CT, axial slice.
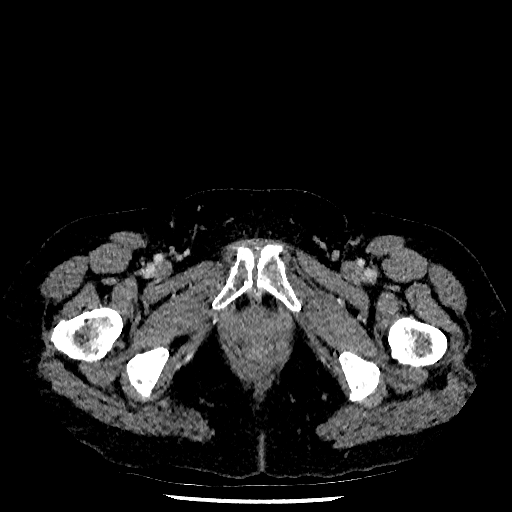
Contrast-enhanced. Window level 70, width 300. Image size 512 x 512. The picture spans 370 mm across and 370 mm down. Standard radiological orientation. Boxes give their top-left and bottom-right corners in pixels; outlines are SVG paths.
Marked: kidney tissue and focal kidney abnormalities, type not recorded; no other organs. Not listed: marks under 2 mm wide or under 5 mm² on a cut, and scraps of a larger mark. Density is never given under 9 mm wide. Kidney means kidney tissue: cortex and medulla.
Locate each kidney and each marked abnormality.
The slice lies below the level of the kidneys, by about 18 cm; no kidney tissue is cut.